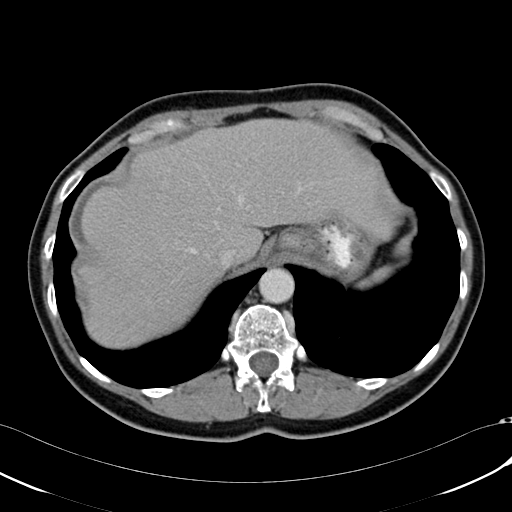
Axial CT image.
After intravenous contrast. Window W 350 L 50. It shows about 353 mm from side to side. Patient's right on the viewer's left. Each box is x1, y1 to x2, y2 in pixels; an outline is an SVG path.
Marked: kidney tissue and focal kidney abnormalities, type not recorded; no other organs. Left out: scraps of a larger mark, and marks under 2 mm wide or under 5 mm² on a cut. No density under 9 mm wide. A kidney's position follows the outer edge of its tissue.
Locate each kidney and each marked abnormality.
No kidney is on this slice, which lies less than 3 cm above the level of the kidneys.